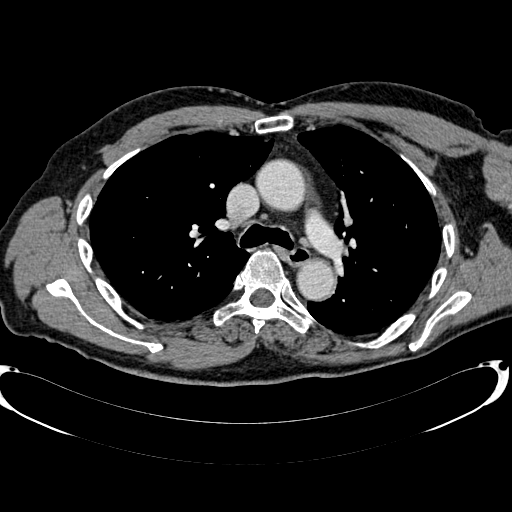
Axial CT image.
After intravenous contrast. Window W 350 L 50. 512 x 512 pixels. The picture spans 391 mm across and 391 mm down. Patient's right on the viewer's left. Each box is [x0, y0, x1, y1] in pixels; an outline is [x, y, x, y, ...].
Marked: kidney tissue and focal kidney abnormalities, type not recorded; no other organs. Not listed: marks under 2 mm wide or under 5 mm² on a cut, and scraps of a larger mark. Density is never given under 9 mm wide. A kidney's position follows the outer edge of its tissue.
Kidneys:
The slice lies above the level of the kidneys, by about 19 cm; no kidney tissue is cut.